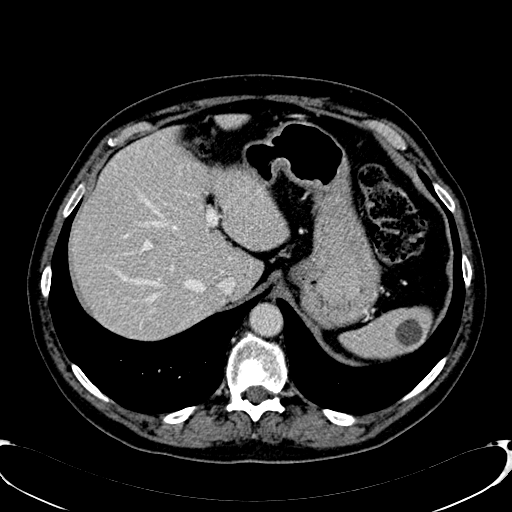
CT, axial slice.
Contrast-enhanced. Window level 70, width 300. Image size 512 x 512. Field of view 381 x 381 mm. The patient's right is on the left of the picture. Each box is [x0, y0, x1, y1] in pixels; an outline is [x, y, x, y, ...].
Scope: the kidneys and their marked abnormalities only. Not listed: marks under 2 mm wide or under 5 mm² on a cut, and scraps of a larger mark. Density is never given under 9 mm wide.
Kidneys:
The slice lies above the level of the kidneys, by about 4 cm; no kidney tissue is cut.